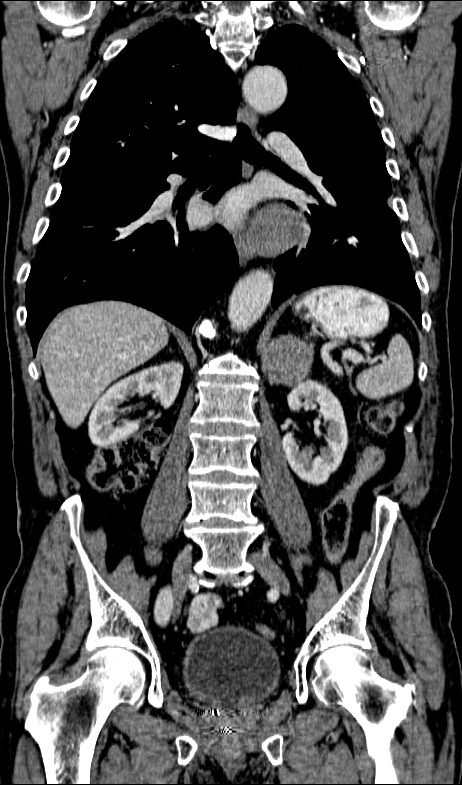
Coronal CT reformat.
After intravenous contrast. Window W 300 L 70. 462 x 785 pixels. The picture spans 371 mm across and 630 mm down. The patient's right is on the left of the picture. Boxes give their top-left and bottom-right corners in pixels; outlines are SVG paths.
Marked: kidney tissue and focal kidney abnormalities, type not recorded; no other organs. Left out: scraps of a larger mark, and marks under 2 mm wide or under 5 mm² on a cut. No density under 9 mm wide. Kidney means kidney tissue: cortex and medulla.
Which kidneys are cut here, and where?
Right kidney tissue: outline M167 363H181L183 368L180 389L177 393L175 402L171 407L165 409L157 400V396L152 389H146L142 392H138L136 396H130L128 400L122 402L115 410L112 423L115 425L137 424L139 428L117 443H113L106 447H97L91 441L88 430L90 415L96 402L110 387L131 374H134L141 370H145L147 368H152L154 366H159L161 364Z. Left kidney tissue: outline M305 381H318L322 385L327 387L339 400L347 426L348 443L343 461L338 469L320 486H313L311 484H308L291 469L285 458L283 448V438L285 434L288 432H291L296 437V440L301 448L307 447L313 451L312 456L314 458L321 454L323 448L328 443V424L323 419L320 413V408L314 400H302L301 403L303 407L299 411H292L289 407V394L298 385Z.
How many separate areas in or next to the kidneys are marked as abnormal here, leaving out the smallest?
None.
No abnormality is recorded in either kidney on this cut.